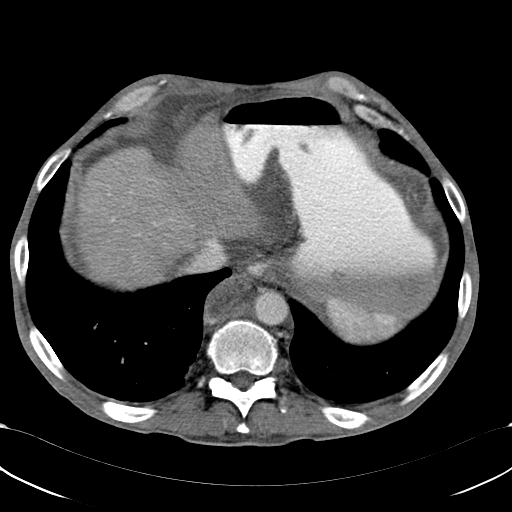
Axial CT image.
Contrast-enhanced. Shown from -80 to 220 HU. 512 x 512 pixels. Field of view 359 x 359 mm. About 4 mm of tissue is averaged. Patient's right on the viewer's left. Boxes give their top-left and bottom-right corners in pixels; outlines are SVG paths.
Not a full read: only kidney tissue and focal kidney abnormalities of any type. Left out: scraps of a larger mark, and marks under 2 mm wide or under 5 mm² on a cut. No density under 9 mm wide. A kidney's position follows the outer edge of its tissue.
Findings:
The slice lies above the level of the kidney, by about 8 cm; no kidney tissue is cut.